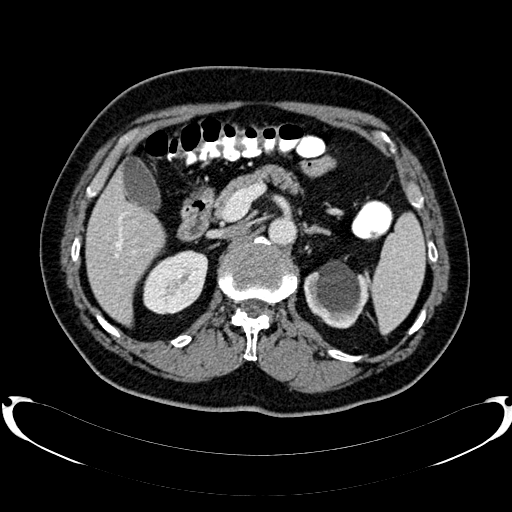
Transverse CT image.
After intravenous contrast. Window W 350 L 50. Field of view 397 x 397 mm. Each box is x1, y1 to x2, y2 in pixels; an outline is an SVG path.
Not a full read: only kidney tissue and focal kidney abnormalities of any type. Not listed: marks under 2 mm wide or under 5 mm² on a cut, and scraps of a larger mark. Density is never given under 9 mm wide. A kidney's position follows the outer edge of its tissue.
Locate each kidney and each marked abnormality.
The right renal parenchyma is at x1=142 y1=250 x2=210 y2=316, cut through its upper pole. The left renal parenchyma is at x1=302 y1=271 x2=370 y2=330, at the level of its upper pole.
No focal lesion is recorded in either kidney on this cut.